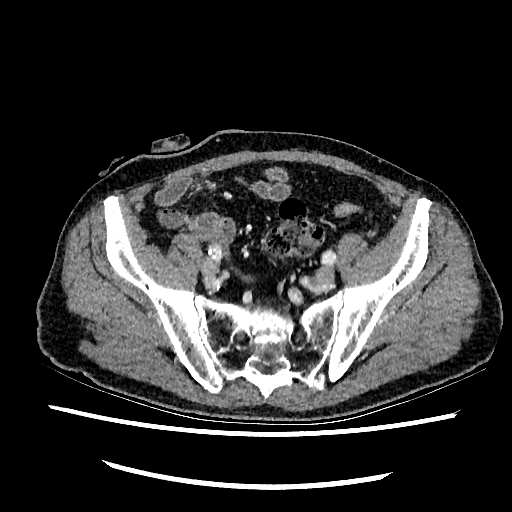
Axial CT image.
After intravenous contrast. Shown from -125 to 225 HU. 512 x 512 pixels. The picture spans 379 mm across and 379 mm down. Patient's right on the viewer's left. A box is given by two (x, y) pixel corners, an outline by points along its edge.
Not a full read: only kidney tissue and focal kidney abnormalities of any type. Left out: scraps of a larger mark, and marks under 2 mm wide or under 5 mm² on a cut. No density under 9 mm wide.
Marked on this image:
The slice lies below the level of the kidneys, by about 11 cm; no kidney tissue is cut.